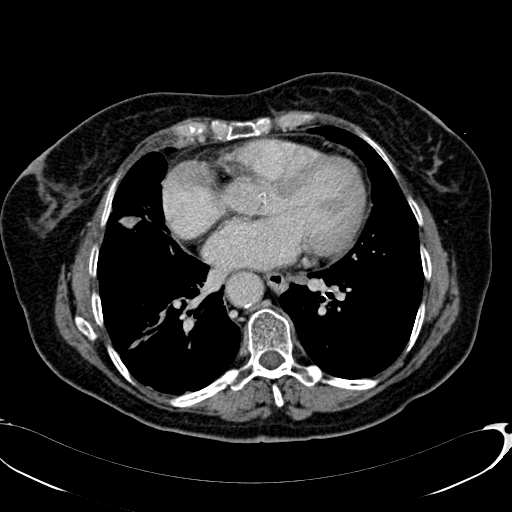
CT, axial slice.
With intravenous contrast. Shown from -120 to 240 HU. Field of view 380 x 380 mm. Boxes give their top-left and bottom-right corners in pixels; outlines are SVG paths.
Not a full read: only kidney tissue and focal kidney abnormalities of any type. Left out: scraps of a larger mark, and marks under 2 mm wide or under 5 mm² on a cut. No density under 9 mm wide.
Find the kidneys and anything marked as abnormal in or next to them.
No kidney is on this slice, which lies about 10 cm above the level of the kidneys.